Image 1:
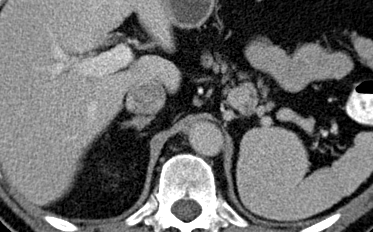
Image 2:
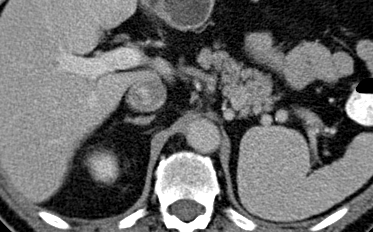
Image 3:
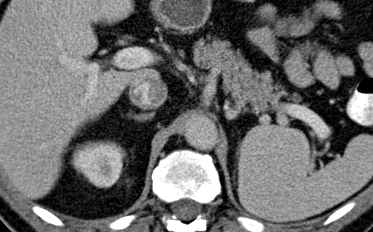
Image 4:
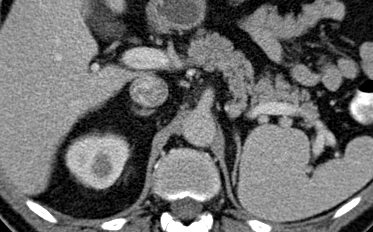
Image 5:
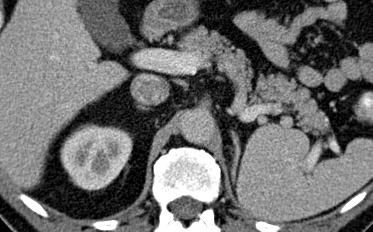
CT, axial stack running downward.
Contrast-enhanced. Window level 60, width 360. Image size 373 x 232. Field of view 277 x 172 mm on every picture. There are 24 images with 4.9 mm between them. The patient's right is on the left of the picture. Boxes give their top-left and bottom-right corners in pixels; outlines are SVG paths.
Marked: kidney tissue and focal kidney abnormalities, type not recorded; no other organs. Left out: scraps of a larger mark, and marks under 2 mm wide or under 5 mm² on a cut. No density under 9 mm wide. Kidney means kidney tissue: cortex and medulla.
Right kidney: first seen on image 2. No abnormality is marked on images 1 to 5.
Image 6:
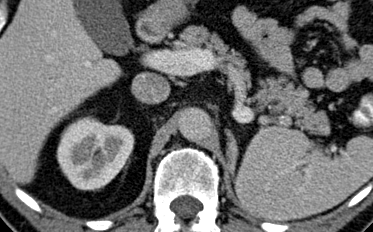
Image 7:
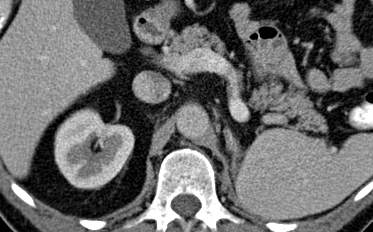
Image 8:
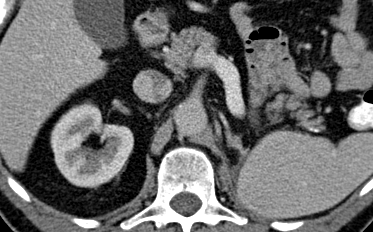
Image 6: right kidney x1=57 y1=116 x2=136 y2=192. No abnormality is marked on images 6 to 8.
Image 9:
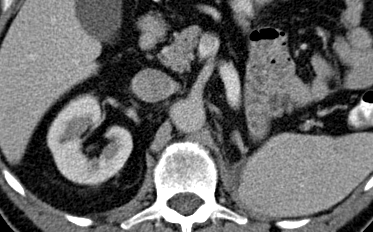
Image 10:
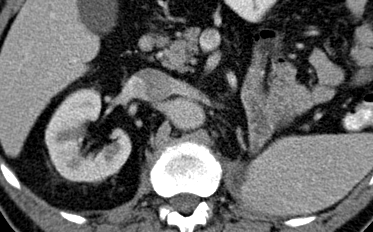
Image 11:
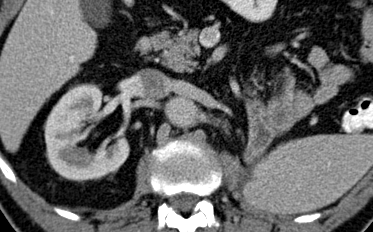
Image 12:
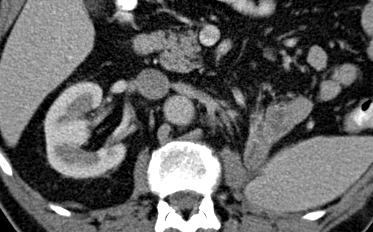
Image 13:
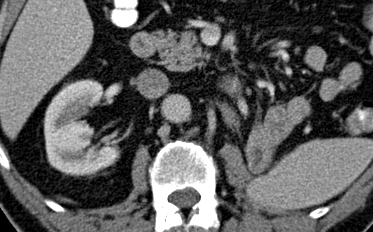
On image 11, right kidney x1=43 y1=84 x2=132 y2=182. No abnormality is marked on images 9 to 13.
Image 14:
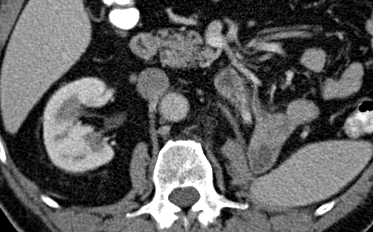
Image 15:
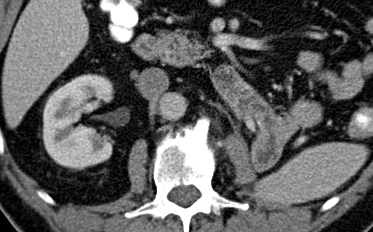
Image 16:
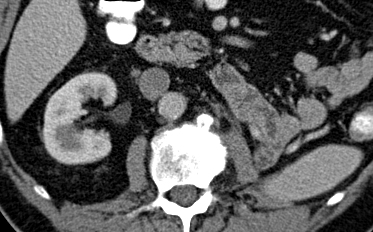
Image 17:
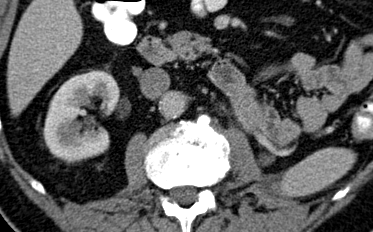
On image 17, right kidney x1=42 y1=69 x2=121 y2=164. No abnormality is marked on images 14 to 17.
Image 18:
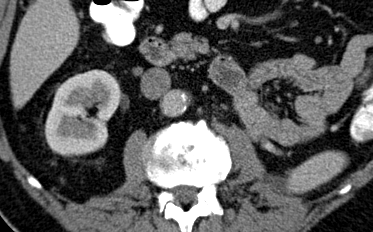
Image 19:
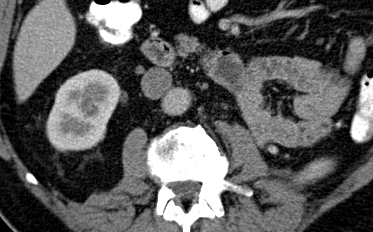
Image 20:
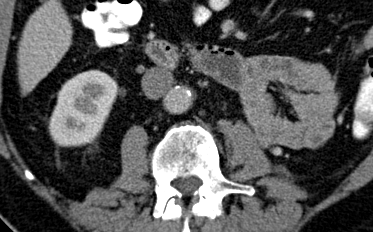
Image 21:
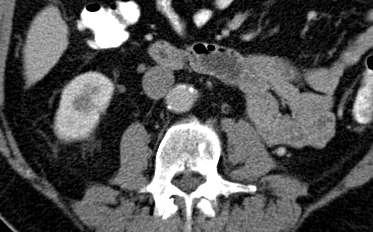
On image 19, right kidney x1=44 y1=68 x2=123 y2=154. Images 18 to 21: no abnormality recorded.
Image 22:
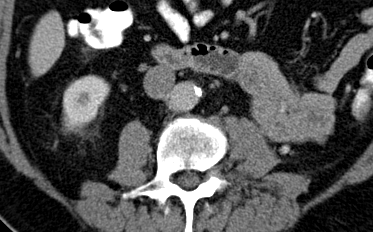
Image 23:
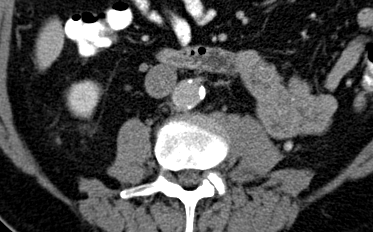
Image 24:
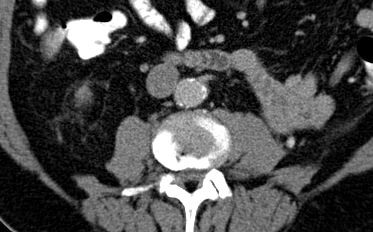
On image 22, right kidney x1=62 y1=73 x2=112 y2=134. Images 22 to 24: no abnormality recorded. The right kidney ends on image 23.
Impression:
The right kidney measures about 13 cm from pole to pole (tissue volume about 210 mL), with no marked abnormalities.
The left renal fossa holds no kidney.